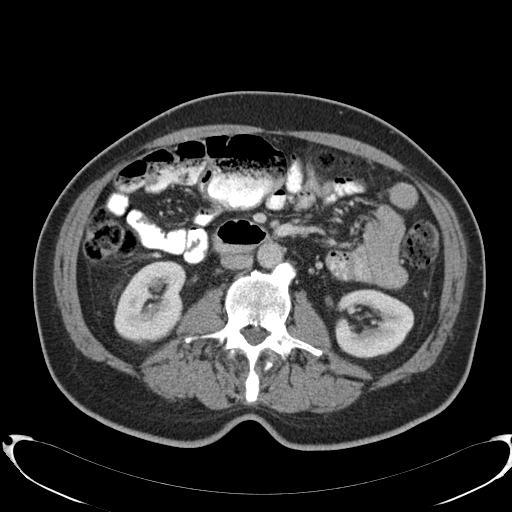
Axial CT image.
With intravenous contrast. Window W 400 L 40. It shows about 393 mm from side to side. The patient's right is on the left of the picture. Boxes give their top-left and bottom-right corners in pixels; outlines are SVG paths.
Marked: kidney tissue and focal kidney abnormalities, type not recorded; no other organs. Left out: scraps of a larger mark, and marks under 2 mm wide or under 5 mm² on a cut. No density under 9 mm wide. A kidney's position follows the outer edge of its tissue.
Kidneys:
Right kidney x1=113 y1=259 x2=187 y2=342. Left kidney x1=334 y1=288 x2=415 y2=359.
No focal abnormality is marked in either kidney on this image.